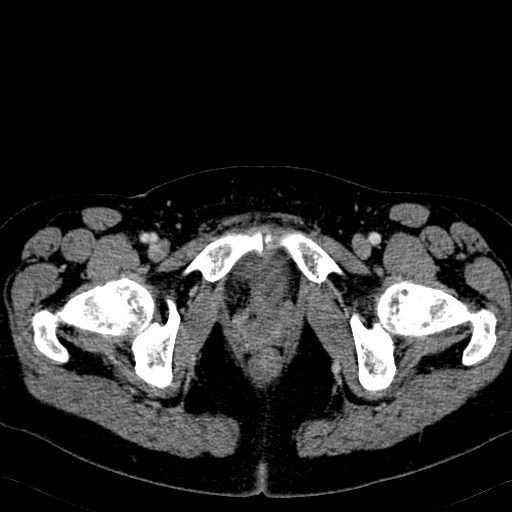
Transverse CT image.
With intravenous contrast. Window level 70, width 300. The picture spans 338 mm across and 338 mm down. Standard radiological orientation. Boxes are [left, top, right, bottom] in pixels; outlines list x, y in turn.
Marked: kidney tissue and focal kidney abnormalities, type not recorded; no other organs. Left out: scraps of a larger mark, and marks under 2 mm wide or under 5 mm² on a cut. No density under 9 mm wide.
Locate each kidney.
No kidney is on this slice, which lies about 18 cm below the level of the kidneys.
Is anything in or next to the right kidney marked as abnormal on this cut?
No.
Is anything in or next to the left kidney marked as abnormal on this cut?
No.